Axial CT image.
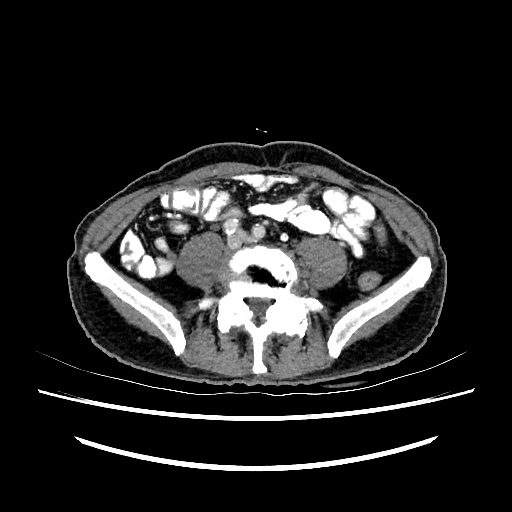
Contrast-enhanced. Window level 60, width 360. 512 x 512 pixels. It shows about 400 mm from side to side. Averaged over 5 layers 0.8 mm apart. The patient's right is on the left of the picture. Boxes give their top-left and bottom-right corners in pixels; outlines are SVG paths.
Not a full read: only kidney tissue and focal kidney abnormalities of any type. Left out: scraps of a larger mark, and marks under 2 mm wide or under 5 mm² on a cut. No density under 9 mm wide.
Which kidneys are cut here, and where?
The slice lies below the level of the kidneys, by roughly 4 cm; no kidney tissue is cut.
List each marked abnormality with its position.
None.